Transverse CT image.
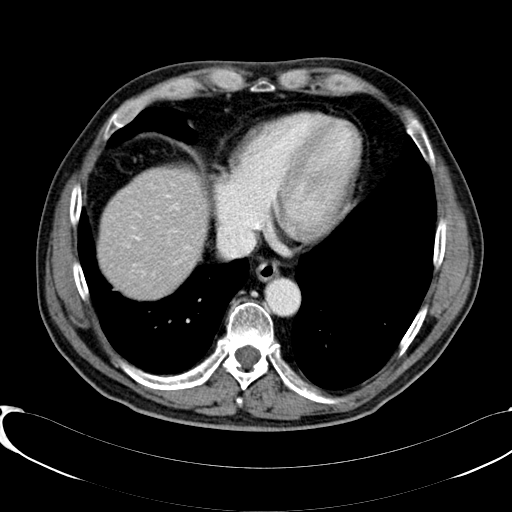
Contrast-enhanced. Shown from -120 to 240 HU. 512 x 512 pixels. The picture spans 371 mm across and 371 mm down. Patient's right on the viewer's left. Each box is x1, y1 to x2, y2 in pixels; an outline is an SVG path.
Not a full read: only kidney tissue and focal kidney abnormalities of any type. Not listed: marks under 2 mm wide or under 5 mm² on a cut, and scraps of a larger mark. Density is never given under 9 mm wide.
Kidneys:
This slice is roughly 8 cm above the level of the kidneys and shows no kidney.